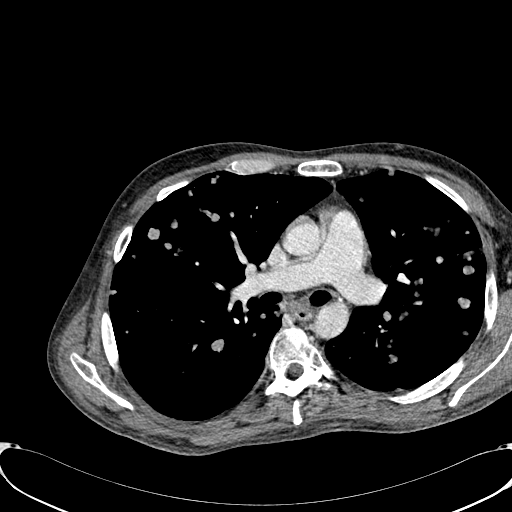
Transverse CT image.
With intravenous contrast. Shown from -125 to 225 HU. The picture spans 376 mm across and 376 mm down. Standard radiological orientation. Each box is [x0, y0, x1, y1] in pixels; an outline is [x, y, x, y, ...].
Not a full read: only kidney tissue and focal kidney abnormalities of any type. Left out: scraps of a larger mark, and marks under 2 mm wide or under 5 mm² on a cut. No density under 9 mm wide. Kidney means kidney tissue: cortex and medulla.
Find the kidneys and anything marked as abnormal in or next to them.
This slice is about 16 cm above the level of the kidneys and shows no kidney.